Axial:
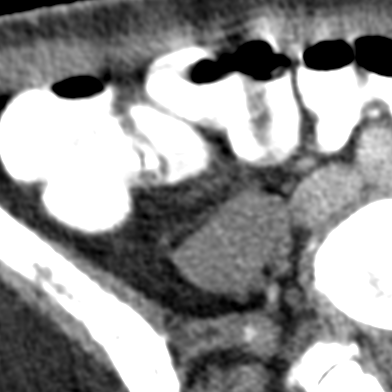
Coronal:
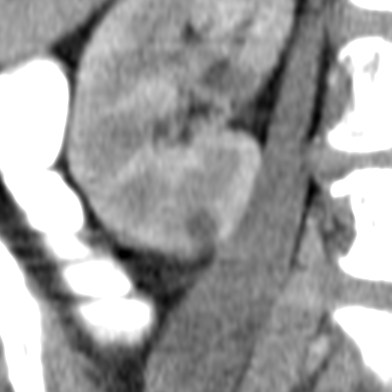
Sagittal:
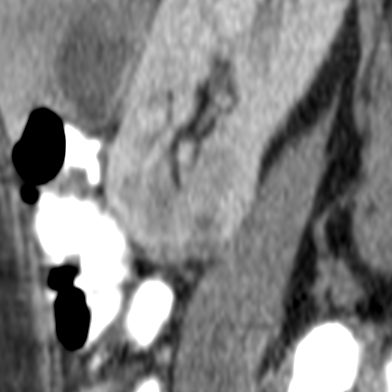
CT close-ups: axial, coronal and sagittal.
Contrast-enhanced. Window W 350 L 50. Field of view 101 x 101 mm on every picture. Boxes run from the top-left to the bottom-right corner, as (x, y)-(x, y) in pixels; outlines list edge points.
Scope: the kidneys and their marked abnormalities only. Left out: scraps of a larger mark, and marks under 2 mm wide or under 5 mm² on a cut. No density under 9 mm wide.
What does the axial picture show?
No right kidney tissue is outlined on this cut, only the focal abnormality.
| Finding | Site and notes | Size | Density | Location |
|---|---|---|---|---|
| focal abnormality, right kidney | - | 10 mm | - | (200, 177)-(244, 193) |
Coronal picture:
Right kidney (67, 0)-(294, 259) (cut off by the picture's edge).
| Finding | Site and notes | Size | Density | Location |
|---|---|---|---|---|
| focal abnormality, right kidney | medial lower third | 7 mm | - | (187, 214)-(216, 243) |
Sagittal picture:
Right kidney tissue: (104, 0)-(348, 268) (partly outside the picture).
| Finding | Site and notes | Size | Density | Location |
|---|---|---|---|---|
| focal abnormality, right kidney | only its edge is cut here | - | - | (194, 218)-(215, 238) |